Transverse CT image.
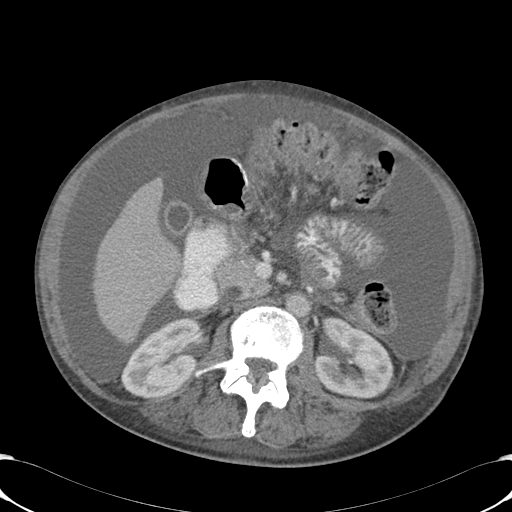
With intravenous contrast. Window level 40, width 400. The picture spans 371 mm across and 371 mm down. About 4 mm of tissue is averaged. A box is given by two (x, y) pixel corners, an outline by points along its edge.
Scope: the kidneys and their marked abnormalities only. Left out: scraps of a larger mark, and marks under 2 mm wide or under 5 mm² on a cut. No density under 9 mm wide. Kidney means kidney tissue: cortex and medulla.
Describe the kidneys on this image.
Right kidney tissue: (120, 317)-(202, 401), at the level of its middle third. Left kidney tissue: (315, 315)-(395, 399), at the level of its middle third.
No focal abnormality is marked in either kidney on this image.